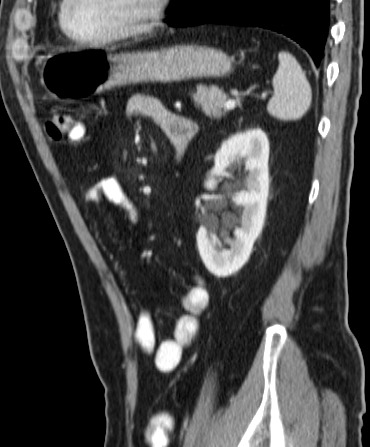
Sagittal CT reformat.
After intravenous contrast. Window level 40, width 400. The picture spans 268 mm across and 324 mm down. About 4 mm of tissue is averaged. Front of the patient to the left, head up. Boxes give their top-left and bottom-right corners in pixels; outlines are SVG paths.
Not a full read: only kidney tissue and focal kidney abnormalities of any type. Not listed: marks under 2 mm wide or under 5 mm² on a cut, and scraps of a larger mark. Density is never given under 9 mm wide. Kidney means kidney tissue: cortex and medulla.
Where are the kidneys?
Left kidney tissue: outline M253 129H259L263 131L269 143L268 173L270 177V188L268 193L266 217L264 220L262 231L253 246L252 252L241 269L237 273L229 277H216L212 273H210L206 268L204 262L199 255L197 246V232L199 228L204 226L209 231L212 241L223 248H226L229 245V242L234 238L235 230L241 222L242 215V210L235 204L234 197L236 193L244 185L246 177L245 165L243 163L239 164L217 177L214 189H207L205 187V182L215 164L216 153L223 143L234 135Z.
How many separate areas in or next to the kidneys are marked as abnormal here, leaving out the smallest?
None.
The left kidney shows no marked focal lesion here.